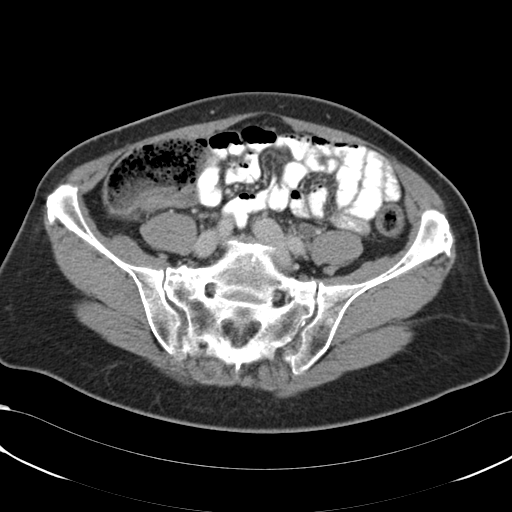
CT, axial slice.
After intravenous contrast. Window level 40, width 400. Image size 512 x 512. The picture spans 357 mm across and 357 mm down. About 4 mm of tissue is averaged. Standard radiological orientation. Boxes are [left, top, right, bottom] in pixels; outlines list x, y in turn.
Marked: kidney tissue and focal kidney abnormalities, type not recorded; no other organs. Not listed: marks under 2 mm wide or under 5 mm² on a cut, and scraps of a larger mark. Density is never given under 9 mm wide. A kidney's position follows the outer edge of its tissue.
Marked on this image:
The slice lies below the level of the kidneys, by roughly 3 cm; no kidney tissue is cut.